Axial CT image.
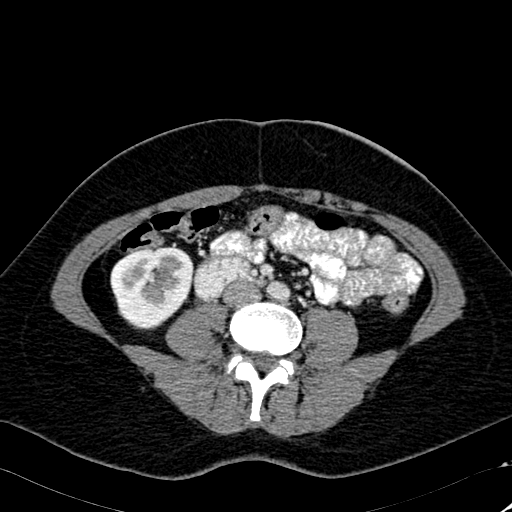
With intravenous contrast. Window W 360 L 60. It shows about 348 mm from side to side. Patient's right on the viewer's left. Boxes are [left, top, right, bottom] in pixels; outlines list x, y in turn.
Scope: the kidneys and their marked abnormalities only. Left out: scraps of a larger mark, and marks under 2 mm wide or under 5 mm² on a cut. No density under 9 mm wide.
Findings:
Right kidney tissue: outline [162, 248, 177, 248, 183, 250, 188, 254, 193, 265, 193, 280, 184, 302, 173, 315, 156, 327, 140, 328, 126, 320, 118, 311, 117, 301, 110, 283, 112, 269, 117, 261, 122, 257, 146, 249, 153, 250], at the level of its lower third. The left kidney is not seen on this cut.
No focal abnormality is marked in the right kidney on this image.